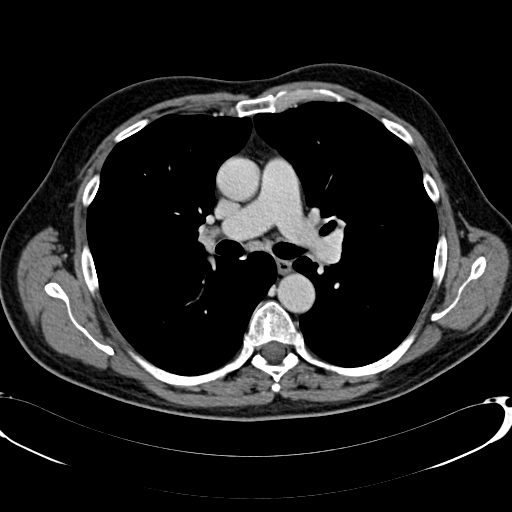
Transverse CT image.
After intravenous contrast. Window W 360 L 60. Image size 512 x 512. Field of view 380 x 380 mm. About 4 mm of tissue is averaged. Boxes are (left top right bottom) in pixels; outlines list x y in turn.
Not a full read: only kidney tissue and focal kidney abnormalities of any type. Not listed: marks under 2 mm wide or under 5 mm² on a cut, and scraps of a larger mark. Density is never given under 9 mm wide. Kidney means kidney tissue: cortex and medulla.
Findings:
The slice lies above the level of the kidneys, by roughly 13 cm; no kidney tissue is cut.